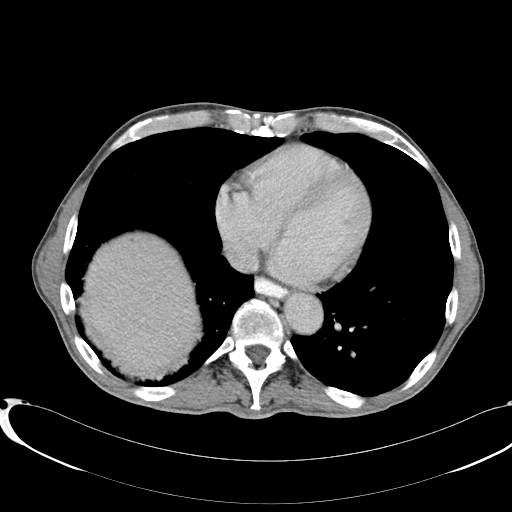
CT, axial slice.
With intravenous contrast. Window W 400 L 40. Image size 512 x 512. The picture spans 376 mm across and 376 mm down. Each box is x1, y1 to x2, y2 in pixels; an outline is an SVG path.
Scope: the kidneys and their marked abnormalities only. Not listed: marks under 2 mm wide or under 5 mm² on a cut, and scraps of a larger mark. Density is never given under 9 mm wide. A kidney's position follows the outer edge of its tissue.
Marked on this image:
This slice is about 6 cm above the level of the kidneys and shows no kidney.